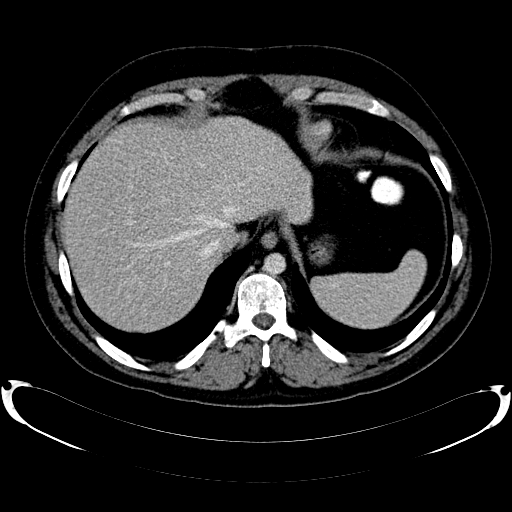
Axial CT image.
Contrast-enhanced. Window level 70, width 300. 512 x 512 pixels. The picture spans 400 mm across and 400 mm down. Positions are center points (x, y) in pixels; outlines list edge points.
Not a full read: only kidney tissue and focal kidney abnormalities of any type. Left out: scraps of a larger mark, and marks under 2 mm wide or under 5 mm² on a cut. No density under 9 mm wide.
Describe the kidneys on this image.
No kidney is on this slice, which lies about 6 cm above the level of the kidneys.